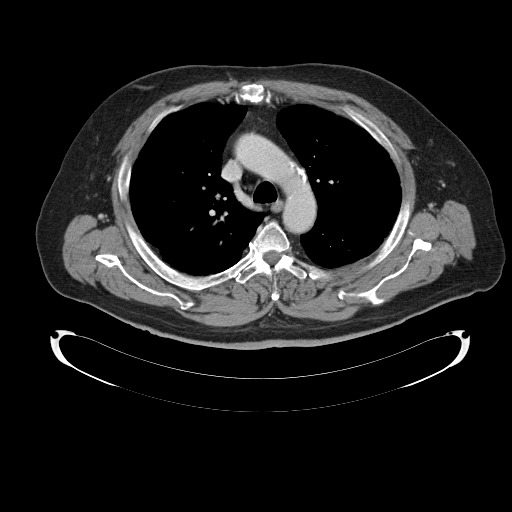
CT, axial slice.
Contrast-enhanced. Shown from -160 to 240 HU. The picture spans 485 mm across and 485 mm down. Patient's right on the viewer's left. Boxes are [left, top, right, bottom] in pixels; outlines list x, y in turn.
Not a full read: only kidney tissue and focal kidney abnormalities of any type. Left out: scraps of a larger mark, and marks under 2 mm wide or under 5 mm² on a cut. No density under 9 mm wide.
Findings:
The slice lies above the level of the kidneys, by roughly 19 cm; no kidney tissue is cut.